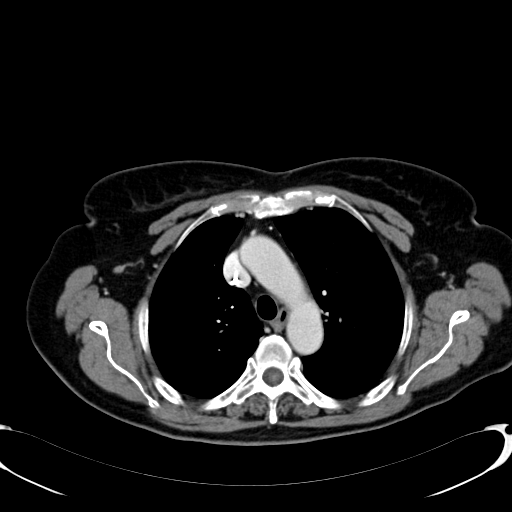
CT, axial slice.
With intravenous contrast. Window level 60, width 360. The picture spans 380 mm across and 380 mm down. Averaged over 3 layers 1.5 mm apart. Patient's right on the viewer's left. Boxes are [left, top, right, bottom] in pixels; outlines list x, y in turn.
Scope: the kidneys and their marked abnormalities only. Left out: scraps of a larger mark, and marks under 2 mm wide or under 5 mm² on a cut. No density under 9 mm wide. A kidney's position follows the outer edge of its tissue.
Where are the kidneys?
The slice lies above the level of the kidneys, by roughly 18 cm; no kidney tissue is cut.
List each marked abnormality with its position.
None.